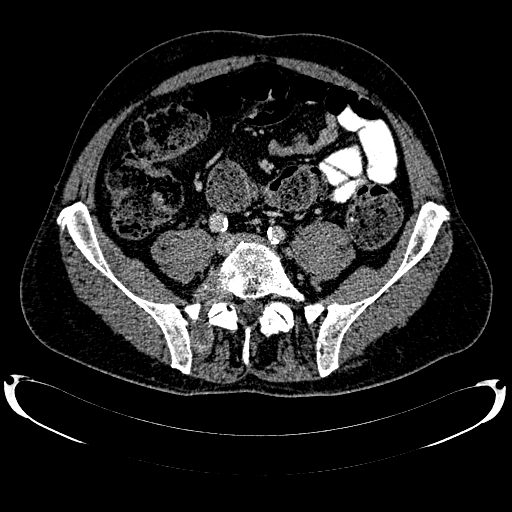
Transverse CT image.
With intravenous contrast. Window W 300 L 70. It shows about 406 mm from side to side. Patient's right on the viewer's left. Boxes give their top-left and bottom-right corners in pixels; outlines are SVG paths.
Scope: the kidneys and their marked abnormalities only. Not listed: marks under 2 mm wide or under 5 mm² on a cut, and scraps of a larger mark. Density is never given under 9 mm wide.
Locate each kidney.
The slice lies below the level of the kidneys, by roughly 6 cm; no kidney tissue is cut.
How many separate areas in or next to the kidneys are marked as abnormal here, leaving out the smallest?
None.